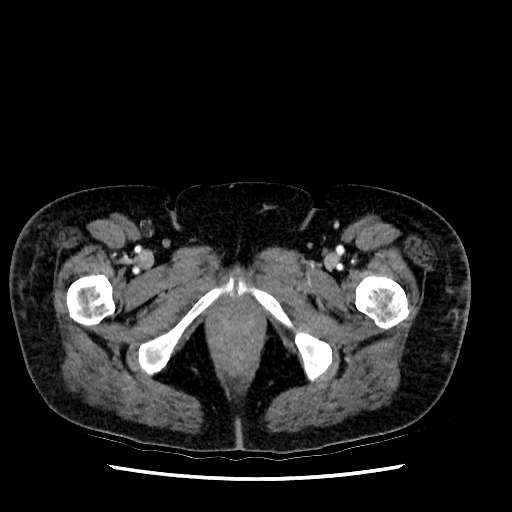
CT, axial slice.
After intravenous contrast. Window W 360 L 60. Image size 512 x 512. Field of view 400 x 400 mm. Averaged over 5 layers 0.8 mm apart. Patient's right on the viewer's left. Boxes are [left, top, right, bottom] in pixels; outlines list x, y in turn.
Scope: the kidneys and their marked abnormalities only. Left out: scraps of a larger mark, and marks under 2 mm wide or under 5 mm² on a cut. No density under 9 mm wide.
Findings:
No kidney is on this slice, which lies roughly 18 cm below the level of the kidneys.